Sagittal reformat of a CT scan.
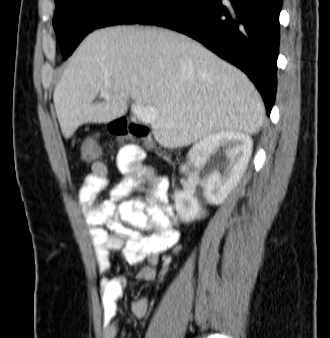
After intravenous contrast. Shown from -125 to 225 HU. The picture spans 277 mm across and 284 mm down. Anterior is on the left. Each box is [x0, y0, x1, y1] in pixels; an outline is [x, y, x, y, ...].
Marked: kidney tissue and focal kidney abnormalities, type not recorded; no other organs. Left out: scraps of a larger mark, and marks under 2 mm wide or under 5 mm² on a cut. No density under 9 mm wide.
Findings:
Right kidney tissue: [173, 129, 255, 225].
No focal abnormality is marked in the right kidney on this image.